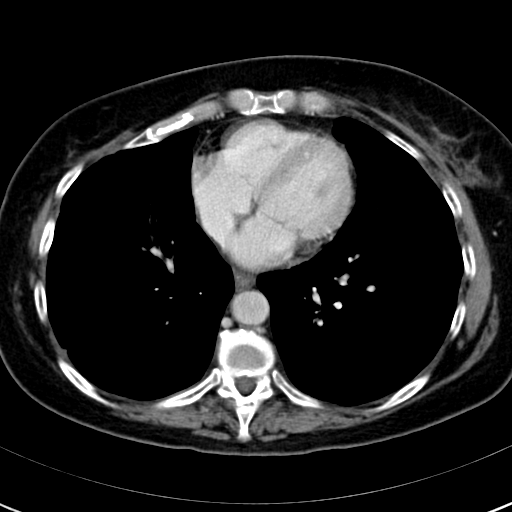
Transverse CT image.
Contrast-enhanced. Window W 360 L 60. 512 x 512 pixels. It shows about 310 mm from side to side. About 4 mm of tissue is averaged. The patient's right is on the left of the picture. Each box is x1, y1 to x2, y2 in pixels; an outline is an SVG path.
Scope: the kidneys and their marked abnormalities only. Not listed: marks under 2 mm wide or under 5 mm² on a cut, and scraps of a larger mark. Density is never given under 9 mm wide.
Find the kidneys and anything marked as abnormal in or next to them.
The slice lies above the level of the kidneys, by about 8 cm; no kidney tissue is cut.